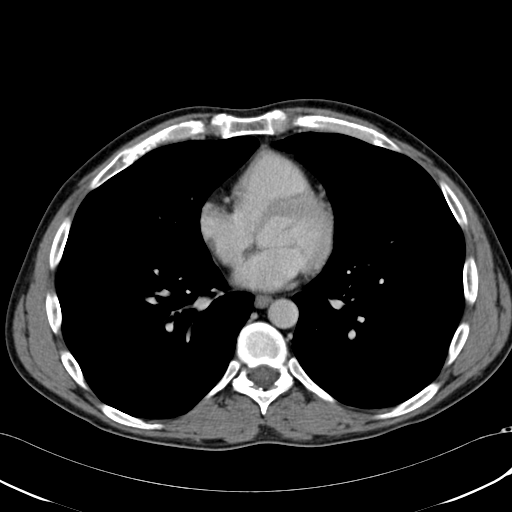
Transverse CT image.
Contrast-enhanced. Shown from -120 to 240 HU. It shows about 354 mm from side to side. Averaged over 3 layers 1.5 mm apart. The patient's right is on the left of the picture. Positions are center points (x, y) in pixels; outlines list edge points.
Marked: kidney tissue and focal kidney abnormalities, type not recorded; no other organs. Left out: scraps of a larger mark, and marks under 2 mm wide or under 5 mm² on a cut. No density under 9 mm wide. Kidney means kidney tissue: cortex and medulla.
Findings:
No kidney is on this slice, which lies roughly 12 cm above the level of the kidneys.